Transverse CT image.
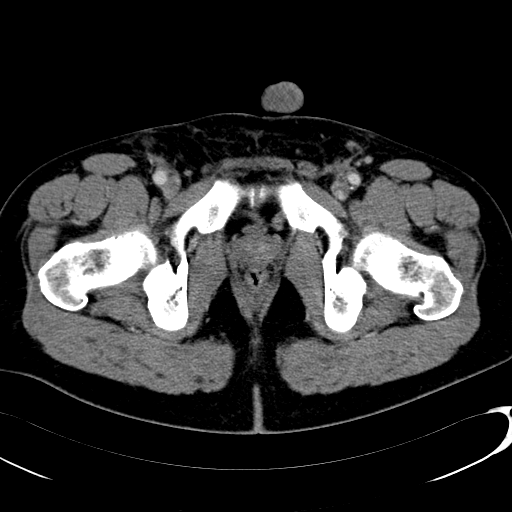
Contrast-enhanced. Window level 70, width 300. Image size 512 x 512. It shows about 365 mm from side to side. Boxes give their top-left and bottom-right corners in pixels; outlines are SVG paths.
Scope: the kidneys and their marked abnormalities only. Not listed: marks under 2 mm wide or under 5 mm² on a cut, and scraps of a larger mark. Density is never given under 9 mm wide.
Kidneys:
This slice is about 21 cm below the level of the kidneys and shows no kidney.